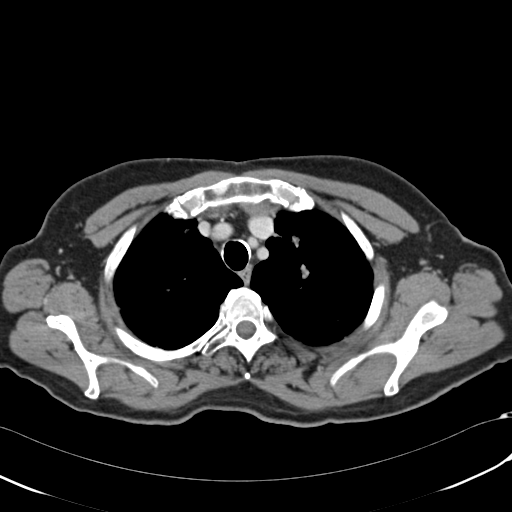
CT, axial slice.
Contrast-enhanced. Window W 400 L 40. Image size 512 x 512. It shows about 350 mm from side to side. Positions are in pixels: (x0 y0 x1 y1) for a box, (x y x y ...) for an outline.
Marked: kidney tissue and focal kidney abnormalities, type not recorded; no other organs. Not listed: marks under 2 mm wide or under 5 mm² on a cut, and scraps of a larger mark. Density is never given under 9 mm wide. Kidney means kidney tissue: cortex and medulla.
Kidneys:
No kidney is on this slice, which lies about 23 cm above the level of the kidneys.